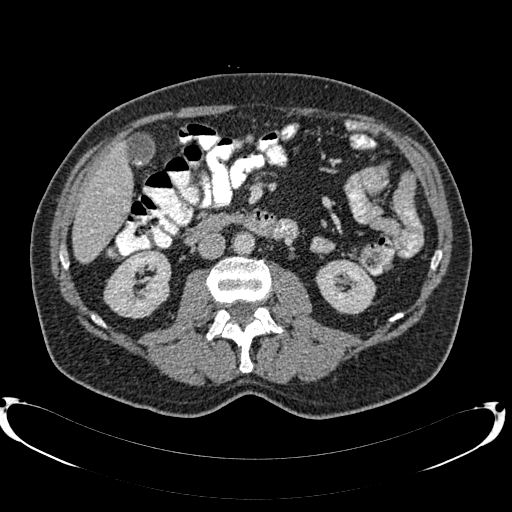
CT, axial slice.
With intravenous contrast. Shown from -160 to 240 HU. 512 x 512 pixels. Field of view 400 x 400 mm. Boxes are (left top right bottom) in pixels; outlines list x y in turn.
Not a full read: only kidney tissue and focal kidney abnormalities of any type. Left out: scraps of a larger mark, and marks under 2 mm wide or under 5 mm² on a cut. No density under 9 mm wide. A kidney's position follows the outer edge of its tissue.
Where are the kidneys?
Right kidney tissue: outline (146 251 160 252 158 253 164 256 169 262 171 275 168 283 168 297 156 310 146 316 132 317 126 314 119 314 111 307 105 297 105 291 106 287 108 286 109 279 113 275 115 270 124 262 129 260 131 256). Left kidney tissue: outline (334 261 350 261 355 263 363 269 372 279 375 285 375 294 370 304 362 312 349 314 339 311 326 301 319 290 317 283 317 275 319 271 329 263), cut through its lower pole.
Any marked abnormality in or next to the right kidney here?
No. The right kidney shows no marked abnormality here.
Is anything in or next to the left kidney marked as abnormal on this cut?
No. No abnormality is recorded in the left kidney on this cut.